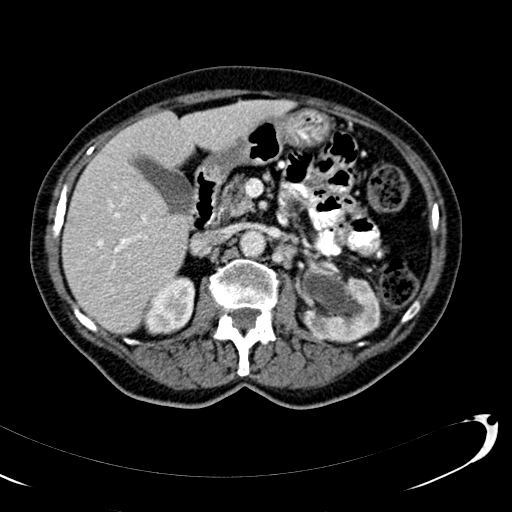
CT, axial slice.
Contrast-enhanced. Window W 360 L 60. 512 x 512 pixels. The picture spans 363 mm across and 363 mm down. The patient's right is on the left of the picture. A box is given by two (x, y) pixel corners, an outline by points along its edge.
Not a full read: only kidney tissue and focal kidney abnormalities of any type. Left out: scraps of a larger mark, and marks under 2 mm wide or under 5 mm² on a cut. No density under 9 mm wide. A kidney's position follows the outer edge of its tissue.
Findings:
Right kidney (145, 276)-(197, 338); the slice crosses its upper pole. Left kidney (301, 276)-(383, 343), at the level of its interpolar region.
No focal abnormality is marked in either kidney on this image.